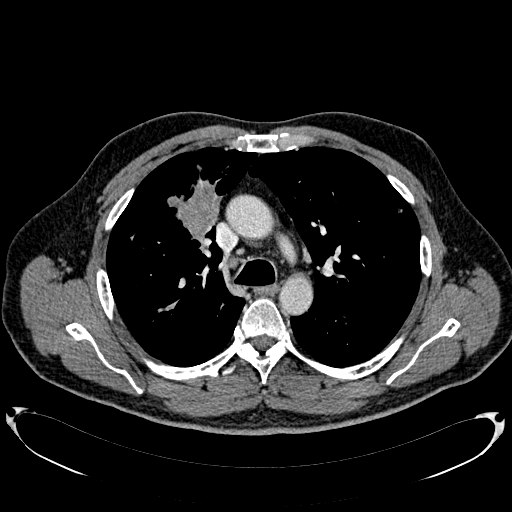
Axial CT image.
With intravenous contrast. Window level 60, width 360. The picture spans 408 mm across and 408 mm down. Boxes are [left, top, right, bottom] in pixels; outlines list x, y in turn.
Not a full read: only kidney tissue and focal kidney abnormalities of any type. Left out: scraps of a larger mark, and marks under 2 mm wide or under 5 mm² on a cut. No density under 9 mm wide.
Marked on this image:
This slice is about 21 cm above the level of the kidneys and shows no kidney.